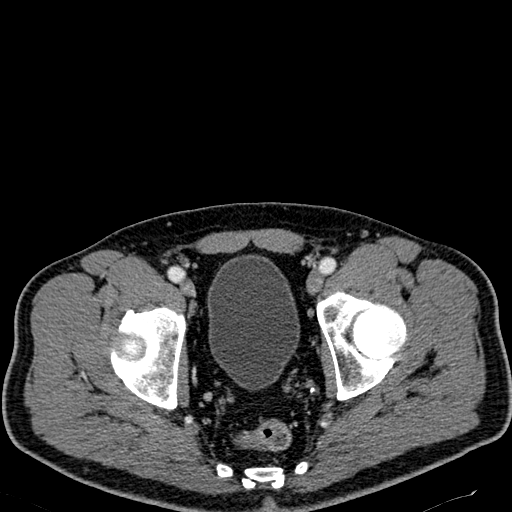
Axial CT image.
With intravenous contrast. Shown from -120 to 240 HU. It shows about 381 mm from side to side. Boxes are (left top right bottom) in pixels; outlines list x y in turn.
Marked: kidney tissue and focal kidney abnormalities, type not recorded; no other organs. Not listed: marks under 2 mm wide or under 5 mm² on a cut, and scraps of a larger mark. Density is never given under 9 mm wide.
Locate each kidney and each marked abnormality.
No kidney is on this slice, which lies about 18 cm below the level of the kidneys.